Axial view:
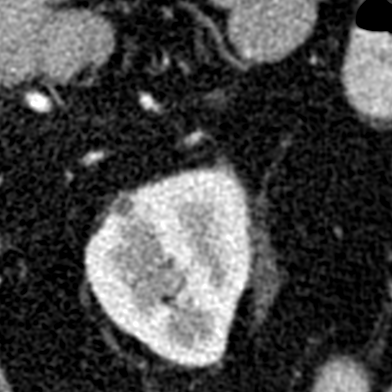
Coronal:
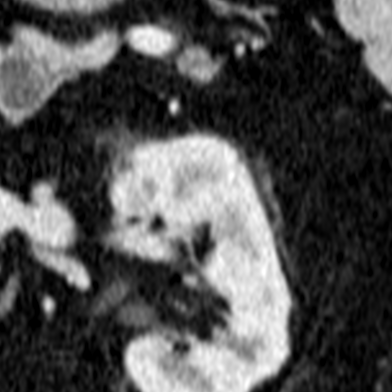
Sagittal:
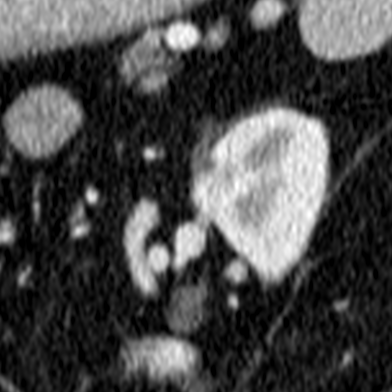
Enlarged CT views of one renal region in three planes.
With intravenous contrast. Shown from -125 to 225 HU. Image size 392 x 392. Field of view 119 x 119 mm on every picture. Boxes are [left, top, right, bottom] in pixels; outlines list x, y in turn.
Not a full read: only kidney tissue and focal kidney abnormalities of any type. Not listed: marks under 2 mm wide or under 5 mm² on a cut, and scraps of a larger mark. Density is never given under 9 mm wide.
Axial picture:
Left kidney [82, 162, 254, 368]; the slice crosses its upper pole.
- Abnormality of the left kidney, anteromedial part, 6 x 5 mm, at [112, 192, 131, 214].
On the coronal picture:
The left renal parenchyma is at [106, 129, 295, 391] (partly outside the picture).
Abnormality of the left kidney, medial upper pole, 6 x 5 mm, at [111, 156, 132, 175].
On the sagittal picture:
Left kidney tissue: in two parts, outline [166, 339, 182, 341, 189, 347, 192, 353, 192, 363, 187, 370, 177, 371, 171, 375, 156, 375, 145, 366, 132, 365, 127, 360, 126, 352, 129, 347, 143, 341, 159, 341] and outline [257, 109, 298, 109, 303, 113, 310, 114, 323, 127, 328, 144, 324, 200, 317, 214, 309, 240, 304, 250, 291, 266, 275, 281, 270, 282, 259, 275, 239, 253, 232, 249, 218, 226, 197, 210, 194, 201, 195, 175, 209, 172, 212, 168, 213, 161, 208, 158, 208, 153, 234, 123, 244, 115, 252, 113].
- 6 x 6 mm abnormality of the left kidney, anterior upper pole, at [193, 156, 215, 175].
Axial [112, 192, 131, 214], coronal [111, 156, 132, 175] and sagittal [193, 156, 215, 175] show the same abnormality: left kidney, anteromedial upper pole, 5 mm wide, 5 mm deep and 5 mm tall on these cuts.